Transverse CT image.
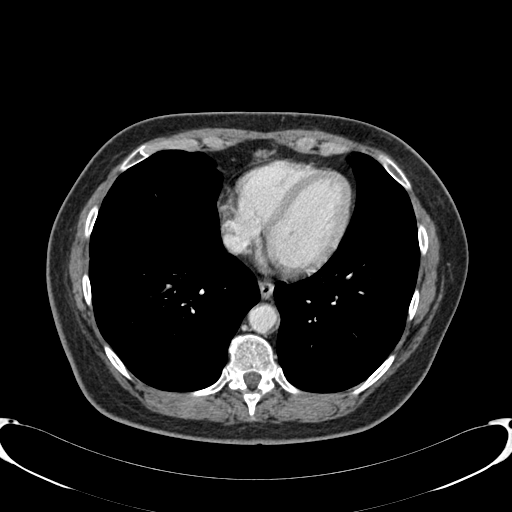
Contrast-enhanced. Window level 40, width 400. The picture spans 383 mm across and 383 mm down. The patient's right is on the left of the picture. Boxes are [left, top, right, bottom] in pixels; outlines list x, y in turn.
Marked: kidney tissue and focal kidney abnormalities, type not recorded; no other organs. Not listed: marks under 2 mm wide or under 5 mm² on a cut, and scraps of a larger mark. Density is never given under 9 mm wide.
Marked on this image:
No kidney is on this slice, which lies about 8 cm above the level of the kidneys.